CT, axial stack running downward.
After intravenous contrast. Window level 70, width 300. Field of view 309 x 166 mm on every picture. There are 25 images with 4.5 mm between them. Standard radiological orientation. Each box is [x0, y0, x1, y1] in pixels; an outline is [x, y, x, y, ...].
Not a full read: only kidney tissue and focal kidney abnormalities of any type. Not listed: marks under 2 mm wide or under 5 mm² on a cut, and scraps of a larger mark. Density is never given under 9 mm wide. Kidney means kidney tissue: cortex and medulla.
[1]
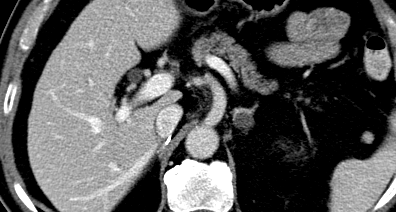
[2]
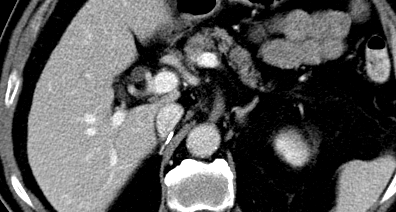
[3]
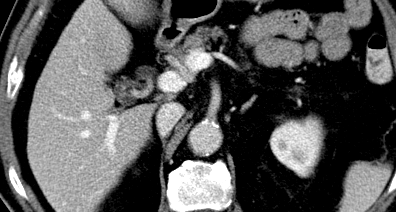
The left kidney comes into view on image 2. On image 2, left kidney [271, 128, 312, 169]. Images 1 to 3: no abnormality recorded.
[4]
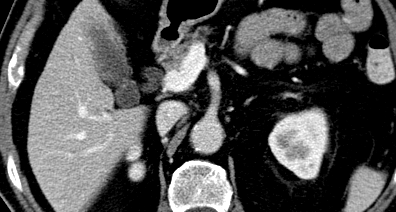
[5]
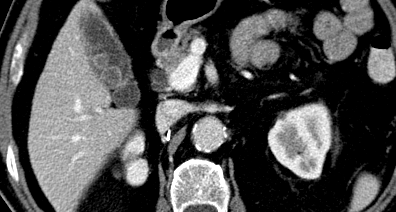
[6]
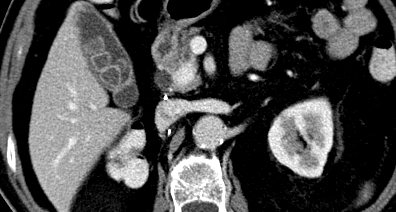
On image 5, left kidney [266, 102, 333, 182]. The left kidney has an abnormality of 5 by 5 mm, anteromedial upper pole, seen on image 5, [278, 111, 286, 120].
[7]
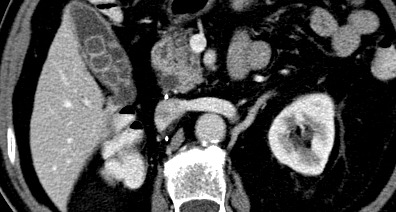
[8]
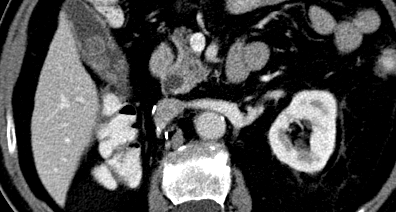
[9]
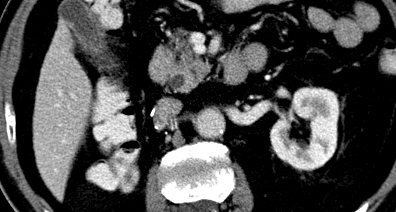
On image 8, left kidney [266, 88, 339, 175]. No abnormality is marked on images 7 to 9.
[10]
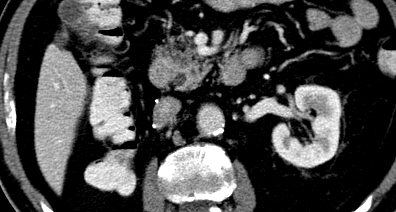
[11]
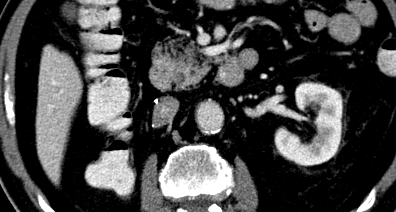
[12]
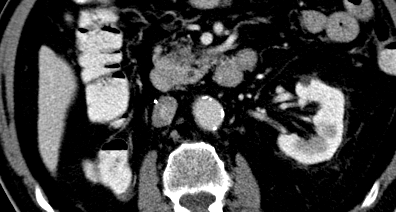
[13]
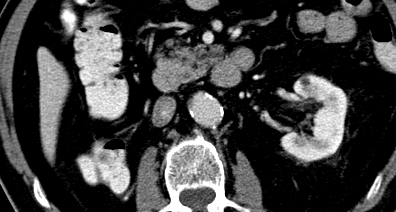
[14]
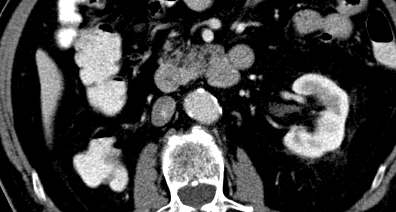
On image 10, left kidney [270, 83, 344, 170]. Abnormality of the left kidney, anterior interpolar region, 8 by 7 mm, seen from image 12 to 13; on image 12 it is at [299, 75, 311, 87].
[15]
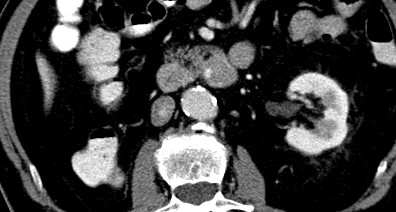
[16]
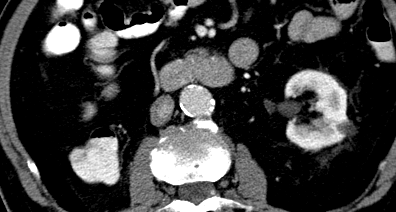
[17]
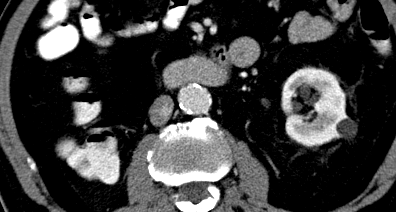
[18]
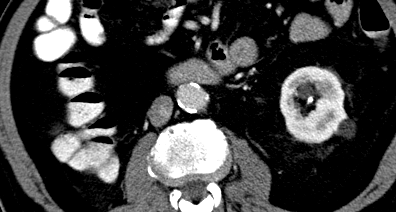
Image 16: left kidney outline [305, 70, 321, 71, 332, 76, 342, 87, 347, 96, 347, 121, 343, 121, 336, 126, 344, 134, 348, 135, 349, 138, 341, 140, 336, 144, 318, 150, 308, 150, 301, 148, 292, 143, 286, 136, 287, 125, 290, 120, 294, 119, 298, 123, 303, 123, 310, 126, 314, 119, 318, 118, 321, 115, 321, 113, 317, 108, 319, 100, 318, 96, 311, 90, 296, 91, 296, 92, 300, 92, 297, 93, 292, 97, 285, 95, 286, 85, 289, 80, 294, 75]. An abnormality on the left continues beyond image 18.
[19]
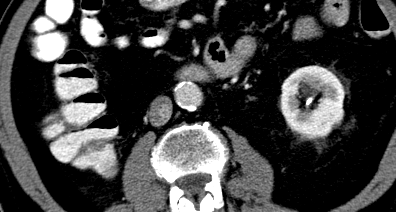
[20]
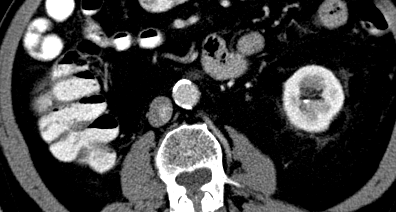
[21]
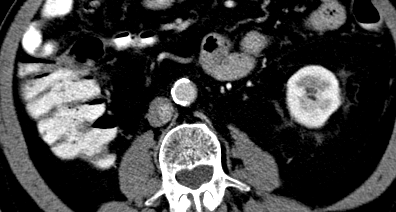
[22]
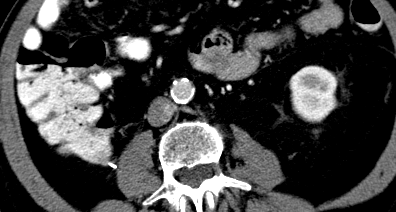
Image 19: left kidney [279, 64, 346, 142]. The left kidney has an abnormality of 17 by 15 mm, posterolateral part, at the junction of the lower pole and interpolar region, on images 16 to 19, widest on image 17 at [336, 118, 359, 140]; about 0 HU inside, near water density.
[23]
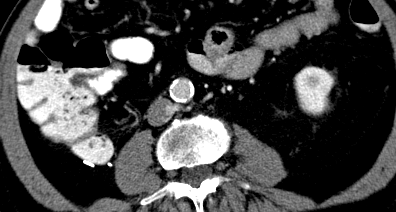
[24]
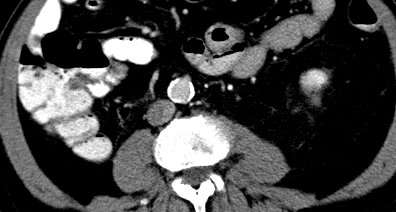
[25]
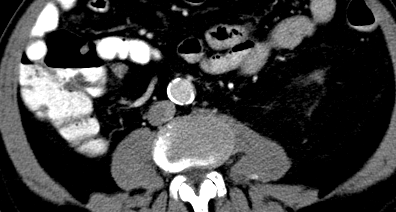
Image 23: left kidney [293, 64, 335, 118]. No abnormality is marked on images 23 to 25. Left kidney: last seen on image 24.
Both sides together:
The right renal fossa holds no kidney.
Left kidney: about 12.5 cm long, about 180 mL of kidney tissue, three marked abnormalities.